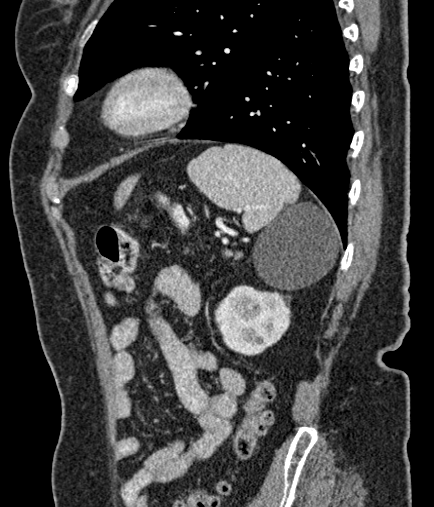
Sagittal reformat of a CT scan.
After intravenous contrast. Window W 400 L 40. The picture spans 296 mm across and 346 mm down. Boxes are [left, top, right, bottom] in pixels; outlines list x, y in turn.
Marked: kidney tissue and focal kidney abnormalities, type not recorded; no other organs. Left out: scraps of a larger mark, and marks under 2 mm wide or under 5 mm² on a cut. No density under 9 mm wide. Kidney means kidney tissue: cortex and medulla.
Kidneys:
The left renal parenchyma is at [214, 285, 292, 356].
62 mm abnormality of the left kidney, outline [298, 202, 310, 202, 324, 213, 335, 230, 339, 242, 339, 254, 334, 265, 322, 279, 298, 290, 287, 291, 276, 288, 260, 278, 253, 264, 253, 251, 255, 244, 264, 227, 282, 209]; about 5 HU inside, near water density, hypodense to the adjacent parenchyma (115 HU). Abnormality of the left kidney, 6 mm, at [254, 335, 265, 346].
Impression: two marked abnormalities on this image, the largest 62 mm on the left.